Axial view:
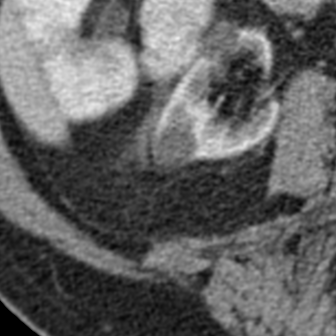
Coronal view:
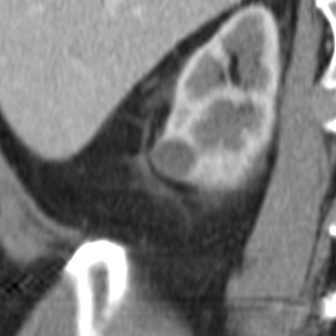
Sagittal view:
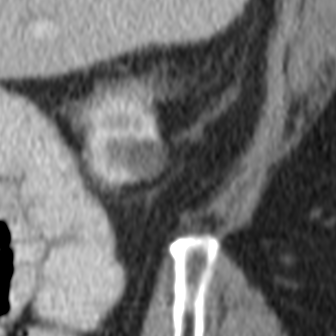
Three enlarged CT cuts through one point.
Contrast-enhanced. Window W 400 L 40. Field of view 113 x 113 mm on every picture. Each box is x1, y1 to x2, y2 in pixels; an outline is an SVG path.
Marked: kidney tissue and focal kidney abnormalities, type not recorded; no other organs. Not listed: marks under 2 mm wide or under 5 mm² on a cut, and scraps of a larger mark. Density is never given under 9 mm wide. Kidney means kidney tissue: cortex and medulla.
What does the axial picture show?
Right kidney tissue: in two parts, outline M200 53L212 59L230 58L231 61L217 79L211 95L213 106L227 118H240L251 114L268 99L278 103L281 110L278 121L263 140L254 147L227 158H199L197 160H191L190 157L197 150L199 141L189 127L183 123H170L166 125L158 137V144L156 147L151 145L154 137V127L160 115L171 102V99Z and outline M242 27L259 29L268 40L270 45V53L272 55V67L266 72L259 63V59L257 57H247L239 61L232 60V57L235 55L239 47Z.
- The right kidney has a focal abnormality of 17 by 14 mm, posterolateral part, at x1=152 y1=121 x2=201 y2=171; about 20 HU inside, near water density, darker than the nearby kidney tissue (about 120 HU).
- The right kidney has a focal abnormality of 16 by 13 mm, anterior part, at x1=198 y1=18 x2=243 y2=61; mean about 15 HU, close to water in density.
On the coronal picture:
Right kidney tissue: outline M247 3L267 4L278 25L280 34L281 68L276 113L265 148L260 155L235 185L221 196L214 198L199 184L189 180L197 162L193 148L179 137L162 139V135L173 111L182 72L186 68L189 58L221 28L224 22L227 21L234 12Z.
Focal abnormality of the right kidney, lateral part, 16 by 15 mm, at x1=148 y1=135 x2=200 y2=183.
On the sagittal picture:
Right kidney tissue: outline M109 95H130L138 97L153 111L158 131L157 137L139 138L123 153V161L130 181L128 184L118 186L109 185L101 180L90 144L89 116L96 111L104 98Z.
17 by 15 mm focal abnormality of the right kidney, posterior part, at x1=121 y1=135 x2=170 y2=185.
The focal abnormality at x1=152 y1=121 x2=201 y2=171 (axial), x1=148 y1=135 x2=200 y2=183 (coronal) and x1=121 y1=135 x2=170 y2=185 (sagittal) is one and the same: right kidney, posterolateral part, at the junction of the lower pole and mid portion, 16 mm wide, 15 mm deep and 15 mm tall on these cuts.